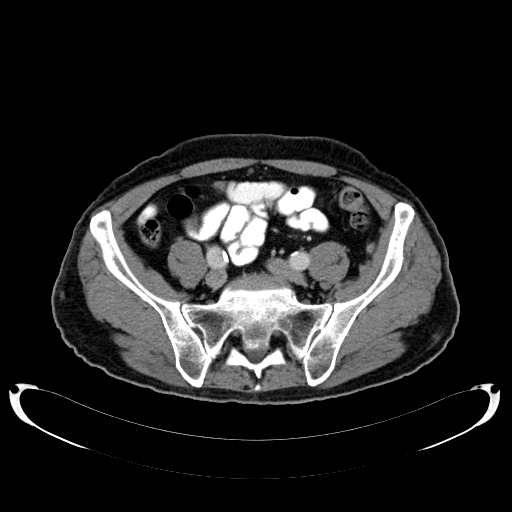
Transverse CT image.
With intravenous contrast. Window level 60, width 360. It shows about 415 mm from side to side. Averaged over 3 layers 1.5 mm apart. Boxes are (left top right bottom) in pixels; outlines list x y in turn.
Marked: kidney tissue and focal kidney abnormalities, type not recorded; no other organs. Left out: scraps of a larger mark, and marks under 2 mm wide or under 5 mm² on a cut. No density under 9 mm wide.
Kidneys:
The slice lies below the level of the kidneys, by about 9 cm; no kidney tissue is cut.